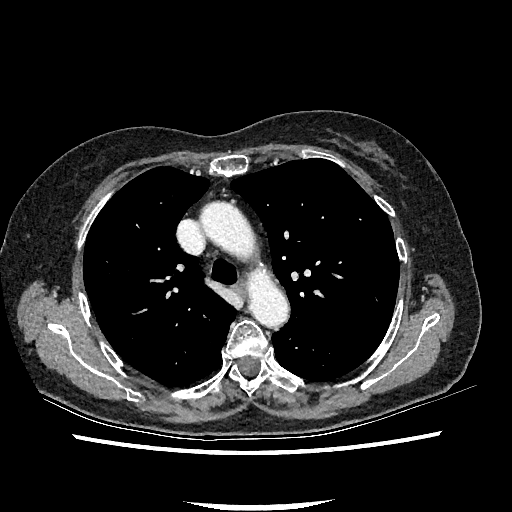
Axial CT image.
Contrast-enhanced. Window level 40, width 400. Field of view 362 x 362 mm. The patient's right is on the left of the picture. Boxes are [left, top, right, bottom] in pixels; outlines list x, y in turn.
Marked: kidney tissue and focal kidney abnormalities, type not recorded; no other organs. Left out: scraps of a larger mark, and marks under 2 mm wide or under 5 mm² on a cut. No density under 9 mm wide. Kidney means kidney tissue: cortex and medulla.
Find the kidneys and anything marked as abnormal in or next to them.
The slice lies above the level of the kidneys, by about 18 cm; no kidney tissue is cut.